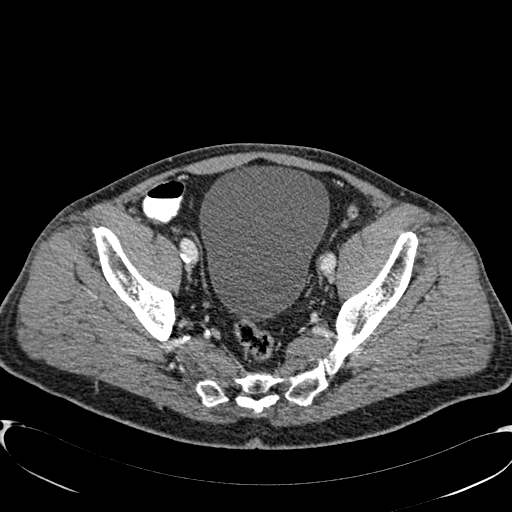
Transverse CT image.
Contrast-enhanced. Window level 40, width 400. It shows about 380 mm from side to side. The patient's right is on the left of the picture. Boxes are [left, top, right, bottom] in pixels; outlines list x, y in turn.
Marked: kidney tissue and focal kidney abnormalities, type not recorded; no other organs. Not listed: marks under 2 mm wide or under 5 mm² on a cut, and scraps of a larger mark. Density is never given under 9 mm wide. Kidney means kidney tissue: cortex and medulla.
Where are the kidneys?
The slice lies below the level of the kidney, by about 12 cm; no kidney tissue is cut.
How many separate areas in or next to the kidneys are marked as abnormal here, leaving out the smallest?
None.